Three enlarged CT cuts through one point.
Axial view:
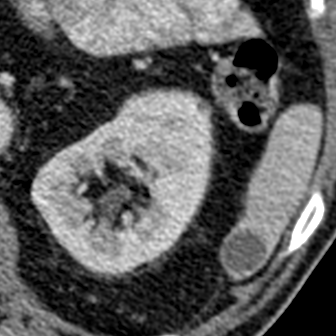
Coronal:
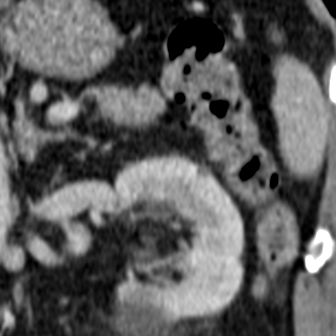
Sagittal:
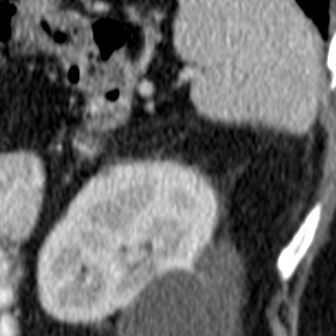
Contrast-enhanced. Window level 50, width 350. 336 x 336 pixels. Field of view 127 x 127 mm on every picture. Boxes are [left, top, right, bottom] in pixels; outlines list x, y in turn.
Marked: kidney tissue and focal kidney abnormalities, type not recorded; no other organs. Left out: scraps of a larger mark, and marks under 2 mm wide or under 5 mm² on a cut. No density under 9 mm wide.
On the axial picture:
Left kidney [30, 88, 216, 276].
Focal abnormality of the left kidney, anterolateral part, 6 by 4 mm, at [194, 100, 213, 114].
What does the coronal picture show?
Left kidney tissue: outline [154, 158, 183, 158, 197, 162, 197, 171, 199, 173, 205, 176, 211, 175, 216, 178, 218, 185, 239, 214, 242, 222, 244, 243, 242, 246, 241, 263, 244, 274, 241, 283, 238, 286, 235, 295, 231, 297, 219, 311, 195, 320, 187, 320, 182, 322, 172, 320, 167, 311, 151, 292, 136, 292, 117, 304, 119, 284, 128, 269, 136, 270, 140, 275, 141, 283, 143, 285, 148, 285, 152, 289, 162, 289, 171, 284, 189, 284, 192, 282, 191, 264, 197, 248, 198, 239, 180, 215, 176, 207, 176, 203, 174, 201, 144, 201, 133, 204, 127, 201, 118, 191, 117, 179, 124, 169, 138, 162].
Left renal focal abnormality, at [112, 289, 179, 335]; partly outside the picture. Focal abnormality of the left kidney, 10 by 7 mm, at [148, 269, 176, 291]. Focal abnormality of the left kidney, lateral part, 5 by 4 mm, at [194, 163, 212, 178].
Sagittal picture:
Left kidney tissue: outline [135, 160, 175, 160, 195, 170, 209, 180, 209, 186, 213, 193, 217, 208, 216, 223, 212, 234, 212, 244, 193, 259, 193, 271, 186, 272, 176, 268, 170, 269, 140, 289, 121, 313, 106, 317, 94, 327, 71, 326, 47, 311, 45, 308, 39, 282, 39, 263, 46, 244, 63, 215, 71, 207, 79, 194, 93, 177, 98, 174, 106, 176, 112, 171, 115, 165, 122, 162].
The left kidney has a focal abnormality of 5 by 4 mm, anterior part, at [99, 163, 115, 179]. Focal abnormality of the left kidney, outline [214, 241, 235, 245, 242, 254, 246, 265, 247, 284, 242, 301, 242, 322, 244, 330, 242, 335, 117, 335, 118, 325, 127, 303, 144, 284, 171, 268, 191, 271, 192, 260, 196, 254, 208, 247]; cut off by the picture's edge.
The focal abnormality at [194, 100, 213, 114] (axial), [194, 163, 212, 178] (coronal) and [99, 163, 115, 179] (sagittal) is one and the same: left kidney, 6 x 5 x 5 mm (transverse x AP x craniocaudal).